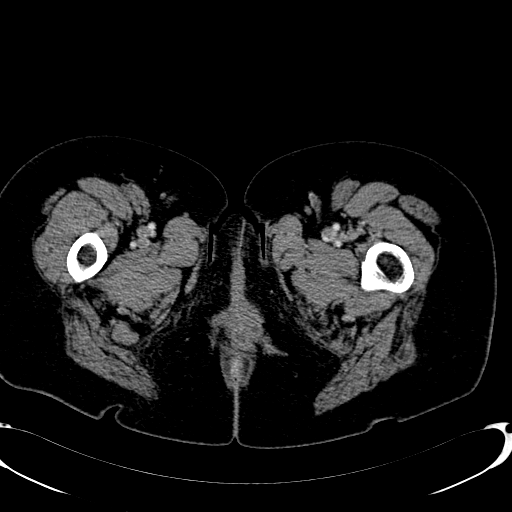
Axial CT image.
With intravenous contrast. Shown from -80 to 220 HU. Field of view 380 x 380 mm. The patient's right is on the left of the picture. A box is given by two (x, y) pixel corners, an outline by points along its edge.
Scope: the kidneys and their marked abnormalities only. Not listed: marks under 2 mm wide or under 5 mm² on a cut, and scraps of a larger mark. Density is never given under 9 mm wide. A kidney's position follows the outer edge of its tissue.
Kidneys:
The slice lies below the level of the kidneys, by about 23 cm; no kidney tissue is cut.